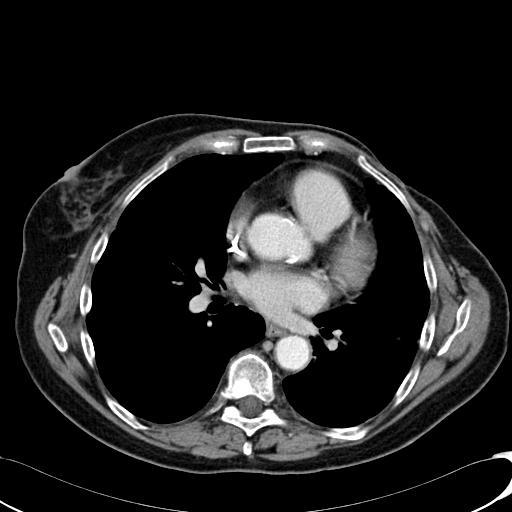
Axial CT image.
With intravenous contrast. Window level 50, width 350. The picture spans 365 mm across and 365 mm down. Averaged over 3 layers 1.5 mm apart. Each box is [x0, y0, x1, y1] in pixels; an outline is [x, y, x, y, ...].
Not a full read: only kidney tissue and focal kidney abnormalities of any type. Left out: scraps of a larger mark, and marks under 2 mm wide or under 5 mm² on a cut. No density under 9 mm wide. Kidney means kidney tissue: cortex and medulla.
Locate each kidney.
No kidney is on this slice, which lies roughly 10 cm above the level of the kidneys.
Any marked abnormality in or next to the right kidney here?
No.
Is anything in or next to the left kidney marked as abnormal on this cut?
No.